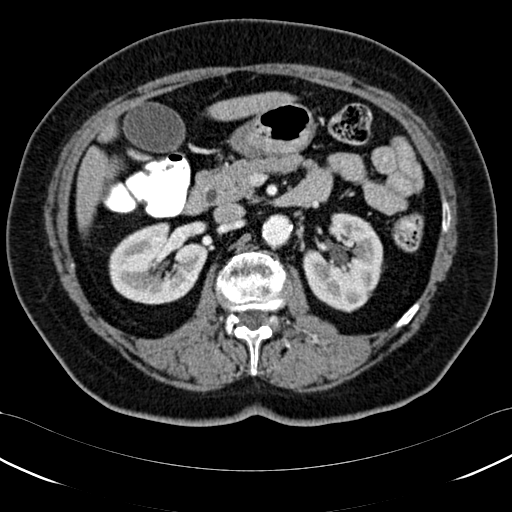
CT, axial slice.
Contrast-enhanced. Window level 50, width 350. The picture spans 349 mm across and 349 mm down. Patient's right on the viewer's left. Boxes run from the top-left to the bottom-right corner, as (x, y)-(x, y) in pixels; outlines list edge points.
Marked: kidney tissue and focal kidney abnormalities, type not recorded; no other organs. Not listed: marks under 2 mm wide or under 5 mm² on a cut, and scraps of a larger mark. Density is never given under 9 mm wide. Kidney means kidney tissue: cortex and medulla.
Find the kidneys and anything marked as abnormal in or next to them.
Right kidney (108, 222)-(209, 306). Left kidney (301, 212)-(385, 313).
No focal abnormality is marked in either kidney on this image.